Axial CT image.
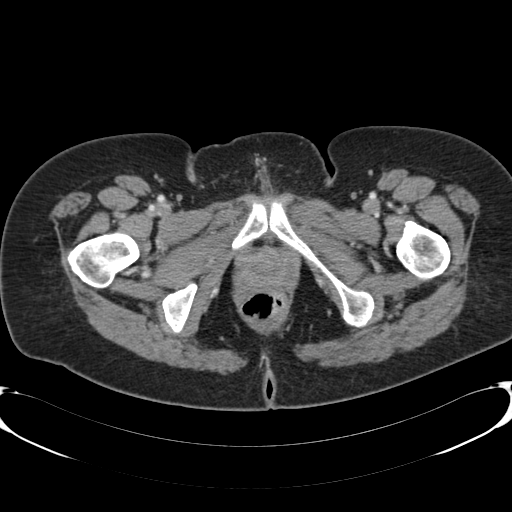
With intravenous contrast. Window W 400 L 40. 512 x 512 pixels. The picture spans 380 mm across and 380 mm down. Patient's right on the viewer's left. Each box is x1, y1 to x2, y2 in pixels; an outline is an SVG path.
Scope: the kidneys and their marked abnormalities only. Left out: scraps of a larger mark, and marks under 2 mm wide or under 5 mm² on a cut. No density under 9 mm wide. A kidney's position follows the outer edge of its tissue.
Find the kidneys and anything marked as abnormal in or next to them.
No kidney is on this slice, which lies roughly 19 cm below the level of the kidney.